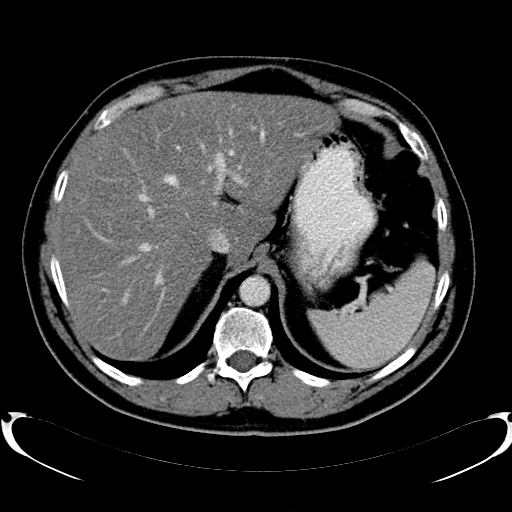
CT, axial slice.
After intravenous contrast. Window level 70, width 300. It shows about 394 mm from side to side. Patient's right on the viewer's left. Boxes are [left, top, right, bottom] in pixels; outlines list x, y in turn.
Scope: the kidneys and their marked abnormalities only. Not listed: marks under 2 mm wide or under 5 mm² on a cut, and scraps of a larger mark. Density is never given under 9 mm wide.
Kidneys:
This slice is less than 3 cm above the level of the kidneys and shows no kidney.